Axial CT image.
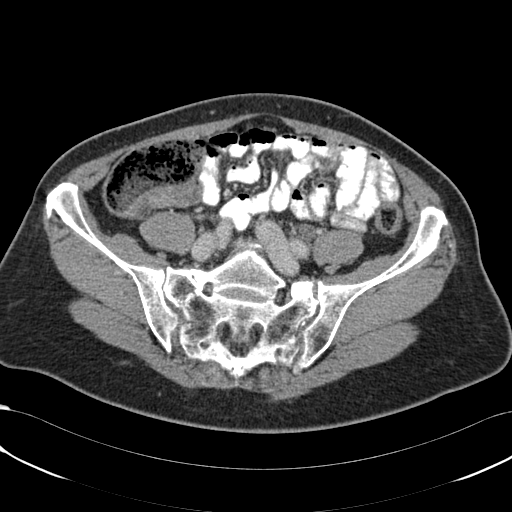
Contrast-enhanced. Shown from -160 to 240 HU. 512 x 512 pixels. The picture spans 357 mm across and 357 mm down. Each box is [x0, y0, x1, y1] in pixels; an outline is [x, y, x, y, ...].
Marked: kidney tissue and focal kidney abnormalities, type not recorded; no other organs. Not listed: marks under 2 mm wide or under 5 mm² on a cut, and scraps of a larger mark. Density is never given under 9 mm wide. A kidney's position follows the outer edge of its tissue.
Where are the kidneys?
The slice lies below the level of the kidneys, by roughly 3 cm; no kidney tissue is cut.
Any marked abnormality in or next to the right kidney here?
No.
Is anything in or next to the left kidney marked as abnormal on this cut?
No.